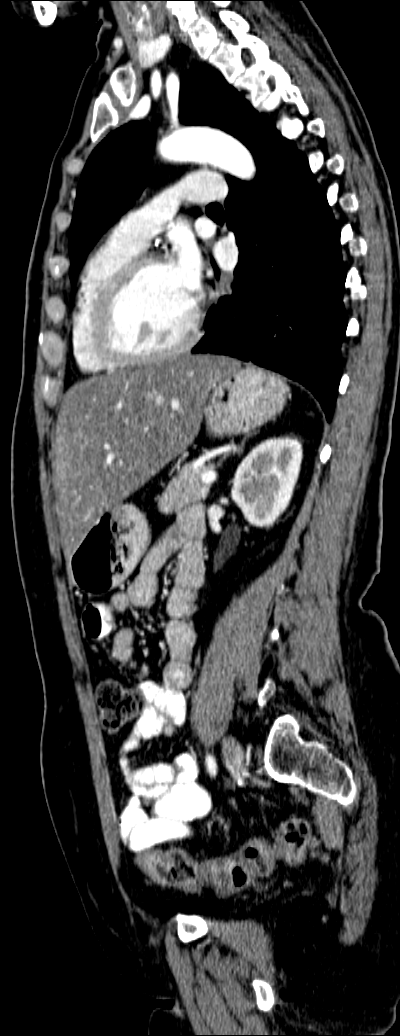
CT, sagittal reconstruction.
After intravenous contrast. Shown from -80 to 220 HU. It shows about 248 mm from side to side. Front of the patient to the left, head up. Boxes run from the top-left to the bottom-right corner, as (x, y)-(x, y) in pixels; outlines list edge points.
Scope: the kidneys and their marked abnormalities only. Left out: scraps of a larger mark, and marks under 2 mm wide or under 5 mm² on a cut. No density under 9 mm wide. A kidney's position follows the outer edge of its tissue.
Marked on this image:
Left kidney tissue: outline (273, 437) (292, 437) (298, 440) (302, 452) (301, 463) (299, 465) (298, 469) (299, 475) (296, 479) (294, 490) (292, 492) (289, 502) (275, 522) (268, 526) (255, 526) (251, 524) (250, 521) (244, 516) (242, 509) (234, 502) (232, 498) (231, 493) (234, 487) (234, 474) (241, 461) (255, 447) (257, 447) (265, 440) (269, 440).
The left kidney shows no marked focal abnormality here.